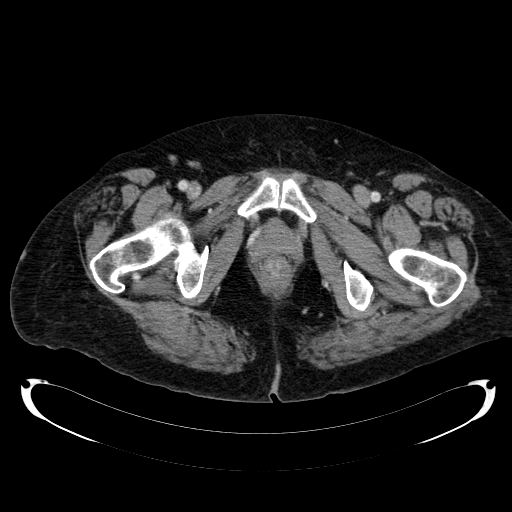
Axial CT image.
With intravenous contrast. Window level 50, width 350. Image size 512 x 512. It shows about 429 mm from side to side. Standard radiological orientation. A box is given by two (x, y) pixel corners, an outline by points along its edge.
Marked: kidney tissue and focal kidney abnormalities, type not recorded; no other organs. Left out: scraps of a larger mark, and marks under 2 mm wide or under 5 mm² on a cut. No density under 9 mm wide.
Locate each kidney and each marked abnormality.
No kidney is on this slice, which lies about 19 cm below the level of the kidney.